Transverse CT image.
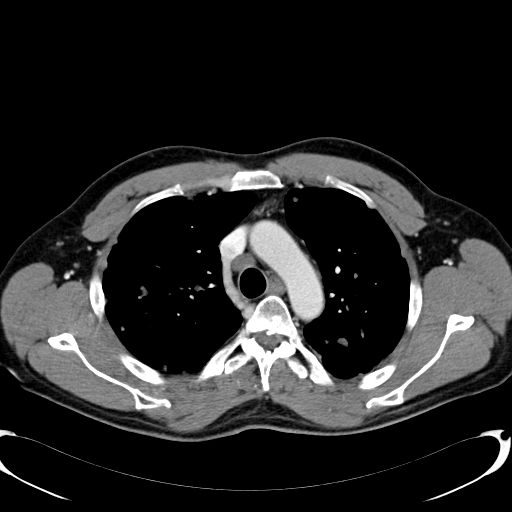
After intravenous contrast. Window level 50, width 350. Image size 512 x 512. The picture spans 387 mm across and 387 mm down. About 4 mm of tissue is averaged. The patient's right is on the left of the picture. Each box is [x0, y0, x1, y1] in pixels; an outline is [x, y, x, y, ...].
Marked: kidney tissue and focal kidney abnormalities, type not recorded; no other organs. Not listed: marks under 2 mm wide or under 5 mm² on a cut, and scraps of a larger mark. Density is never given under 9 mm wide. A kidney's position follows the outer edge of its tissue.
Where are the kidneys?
No kidney is on this slice, which lies roughly 18 cm above the level of the kidney.
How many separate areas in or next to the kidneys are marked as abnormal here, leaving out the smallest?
None.